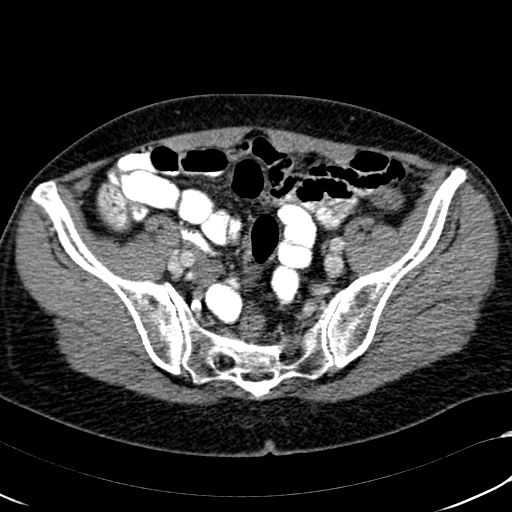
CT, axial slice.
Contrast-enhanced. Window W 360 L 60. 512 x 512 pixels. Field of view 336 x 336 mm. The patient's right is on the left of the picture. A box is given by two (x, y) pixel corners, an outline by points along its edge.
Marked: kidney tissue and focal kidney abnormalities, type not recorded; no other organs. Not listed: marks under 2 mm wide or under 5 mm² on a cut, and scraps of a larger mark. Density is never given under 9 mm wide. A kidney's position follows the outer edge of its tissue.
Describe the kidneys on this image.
This slice is about 9 cm below the level of the kidneys and shows no kidney.